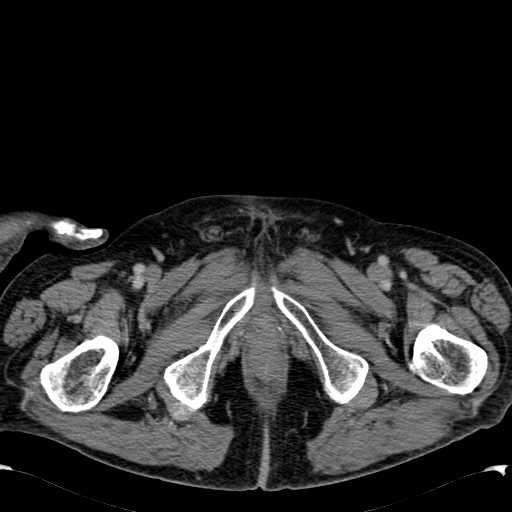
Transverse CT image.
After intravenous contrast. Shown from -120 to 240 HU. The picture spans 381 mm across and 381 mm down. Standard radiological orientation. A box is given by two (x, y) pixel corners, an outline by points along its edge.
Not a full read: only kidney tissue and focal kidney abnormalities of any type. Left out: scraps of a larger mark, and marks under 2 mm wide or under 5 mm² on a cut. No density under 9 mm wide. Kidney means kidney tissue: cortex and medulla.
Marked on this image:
No kidney is on this slice, which lies roughly 24 cm below the level of the kidneys.